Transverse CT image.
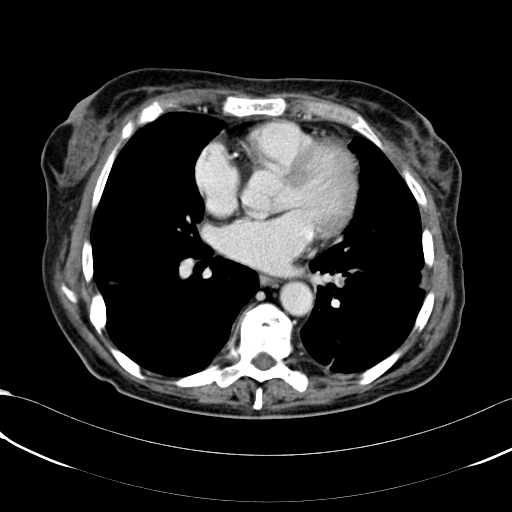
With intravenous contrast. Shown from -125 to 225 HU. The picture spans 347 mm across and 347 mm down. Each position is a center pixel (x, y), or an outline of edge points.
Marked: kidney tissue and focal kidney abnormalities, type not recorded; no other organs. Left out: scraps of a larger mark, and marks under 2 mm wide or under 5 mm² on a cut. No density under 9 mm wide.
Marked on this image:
No kidney is on this slice, which lies roughly 8 cm above the level of the kidneys.